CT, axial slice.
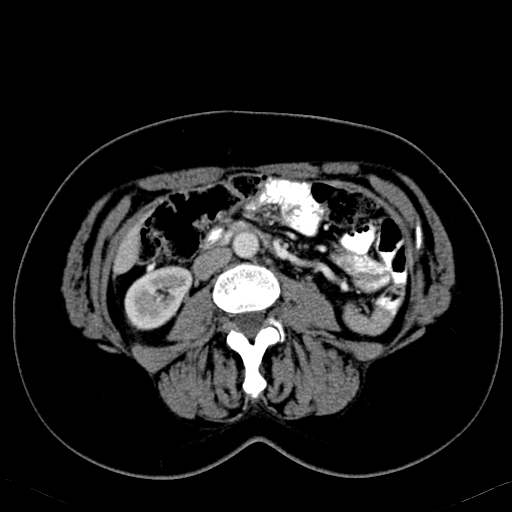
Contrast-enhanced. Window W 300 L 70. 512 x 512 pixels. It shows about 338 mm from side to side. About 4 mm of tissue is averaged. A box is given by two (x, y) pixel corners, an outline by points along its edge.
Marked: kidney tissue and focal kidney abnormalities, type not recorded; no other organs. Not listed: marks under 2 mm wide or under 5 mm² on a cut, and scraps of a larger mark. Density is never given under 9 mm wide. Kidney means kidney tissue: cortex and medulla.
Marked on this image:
Right kidney tissue: outline (162, 267) (179, 267) (186, 269) (191, 275) (192, 274) (191, 289) (182, 300) (178, 310) (168, 321) (157, 329) (142, 331) (130, 321) (125, 312) (125, 295) (128, 289) (139, 278), at the level of its lower pole. No left kidney on this image.
The right kidney shows no marked focal abnormality here.